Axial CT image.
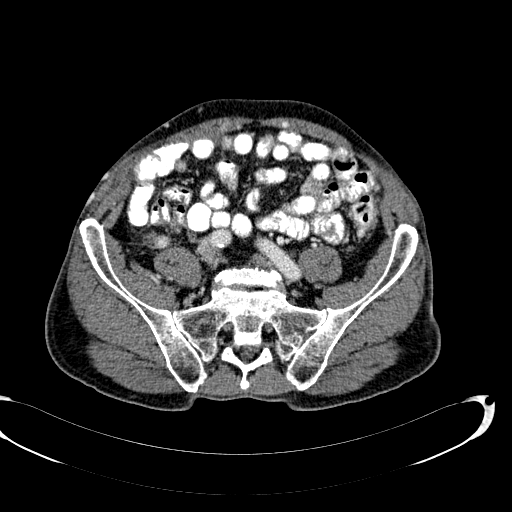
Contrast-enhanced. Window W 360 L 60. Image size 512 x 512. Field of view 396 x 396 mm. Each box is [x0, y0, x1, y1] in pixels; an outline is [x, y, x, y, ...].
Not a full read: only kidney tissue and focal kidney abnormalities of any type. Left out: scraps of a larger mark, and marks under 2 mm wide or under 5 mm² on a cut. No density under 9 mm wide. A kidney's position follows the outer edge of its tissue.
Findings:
No kidney is on this slice, which lies roughly 6 cm below the level of the kidney.